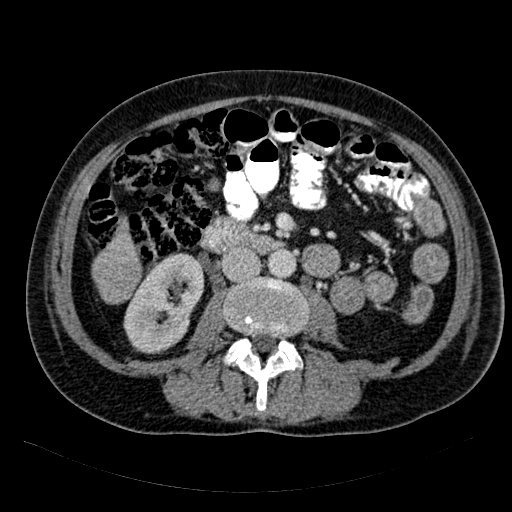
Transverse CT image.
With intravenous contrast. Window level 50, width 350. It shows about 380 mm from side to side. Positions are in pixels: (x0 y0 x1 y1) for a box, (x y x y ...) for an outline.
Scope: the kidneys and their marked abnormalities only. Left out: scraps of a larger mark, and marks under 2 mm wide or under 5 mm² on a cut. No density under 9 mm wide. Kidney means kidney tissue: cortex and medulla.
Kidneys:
Right kidney tissue: (122 252 206 355). No left kidney on this image.
No abnormality is recorded in the right kidney on this cut.